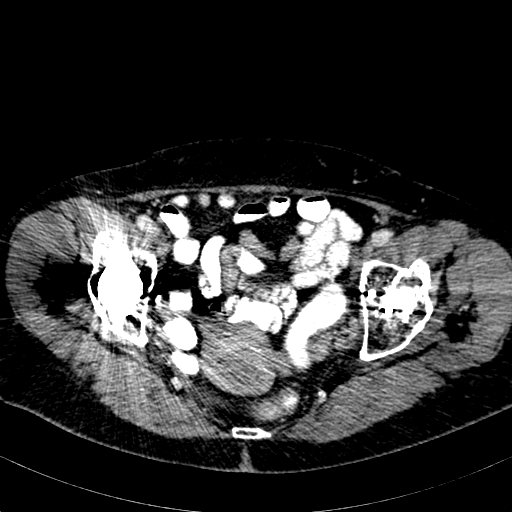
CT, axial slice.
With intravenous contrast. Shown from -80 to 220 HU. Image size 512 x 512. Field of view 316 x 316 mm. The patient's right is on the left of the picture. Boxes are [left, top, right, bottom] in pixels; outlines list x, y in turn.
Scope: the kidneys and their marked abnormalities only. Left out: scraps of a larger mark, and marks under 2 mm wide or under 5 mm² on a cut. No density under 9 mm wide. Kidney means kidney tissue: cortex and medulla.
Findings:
The slice lies below the level of the kidneys, by roughly 15 cm; no kidney tissue is cut.